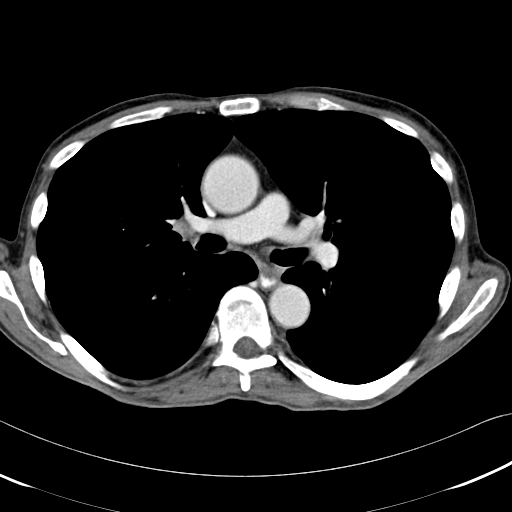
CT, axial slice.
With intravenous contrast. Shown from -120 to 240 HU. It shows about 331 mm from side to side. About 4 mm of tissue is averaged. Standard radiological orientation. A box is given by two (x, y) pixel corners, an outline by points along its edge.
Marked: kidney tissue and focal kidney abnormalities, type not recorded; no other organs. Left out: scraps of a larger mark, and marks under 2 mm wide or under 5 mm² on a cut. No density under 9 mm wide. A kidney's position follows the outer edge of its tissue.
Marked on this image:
The slice lies above the level of the kidneys, by about 12 cm; no kidney tissue is cut.